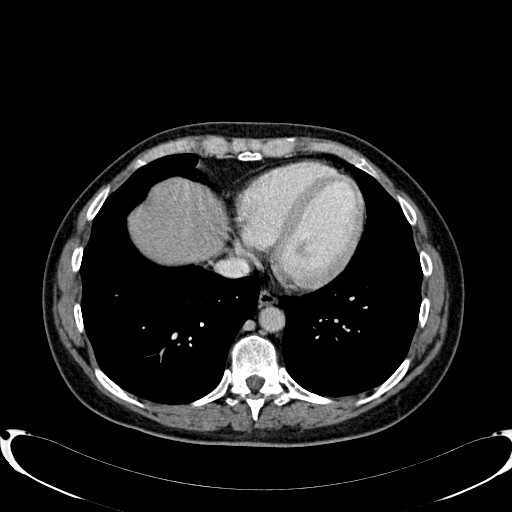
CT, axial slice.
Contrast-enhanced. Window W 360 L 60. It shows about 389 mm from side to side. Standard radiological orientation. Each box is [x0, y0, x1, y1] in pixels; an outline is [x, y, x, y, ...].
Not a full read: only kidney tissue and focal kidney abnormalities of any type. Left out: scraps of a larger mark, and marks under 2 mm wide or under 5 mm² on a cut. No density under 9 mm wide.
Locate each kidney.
This slice is about 6 cm above the level of the kidneys and shows no kidney.
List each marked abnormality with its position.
None.